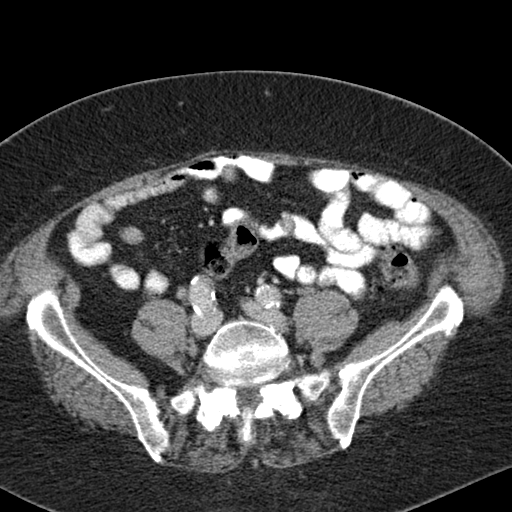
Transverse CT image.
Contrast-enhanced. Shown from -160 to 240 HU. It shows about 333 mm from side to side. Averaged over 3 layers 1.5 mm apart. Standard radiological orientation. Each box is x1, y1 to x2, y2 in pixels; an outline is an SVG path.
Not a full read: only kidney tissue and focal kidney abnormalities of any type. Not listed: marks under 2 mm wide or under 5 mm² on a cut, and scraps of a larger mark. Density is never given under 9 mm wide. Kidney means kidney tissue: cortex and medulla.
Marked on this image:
The slice lies below the level of the kidneys, by about 5 cm; no kidney tissue is cut.